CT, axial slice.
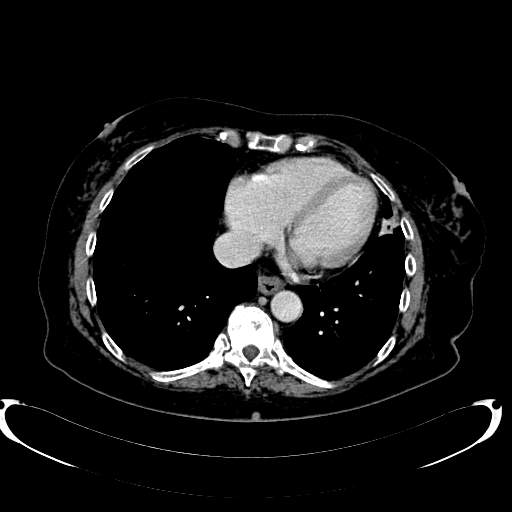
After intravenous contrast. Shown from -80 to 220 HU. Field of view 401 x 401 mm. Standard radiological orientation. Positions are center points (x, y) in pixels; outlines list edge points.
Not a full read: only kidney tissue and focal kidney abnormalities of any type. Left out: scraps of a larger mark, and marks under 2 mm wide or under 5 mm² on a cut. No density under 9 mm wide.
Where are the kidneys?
The slice lies above the level of the kidneys, by roughly 6 cm; no kidney tissue is cut.
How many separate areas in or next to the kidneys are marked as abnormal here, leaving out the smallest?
None.